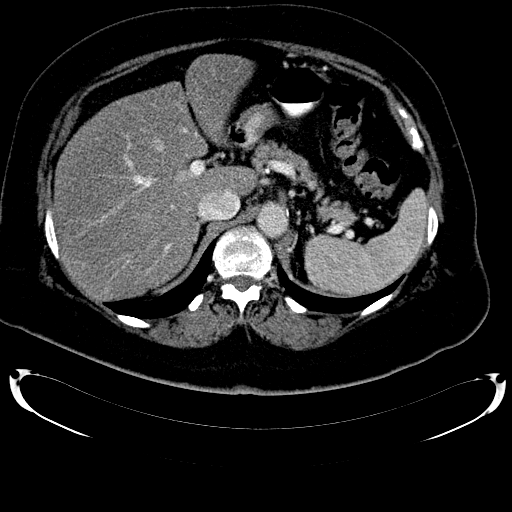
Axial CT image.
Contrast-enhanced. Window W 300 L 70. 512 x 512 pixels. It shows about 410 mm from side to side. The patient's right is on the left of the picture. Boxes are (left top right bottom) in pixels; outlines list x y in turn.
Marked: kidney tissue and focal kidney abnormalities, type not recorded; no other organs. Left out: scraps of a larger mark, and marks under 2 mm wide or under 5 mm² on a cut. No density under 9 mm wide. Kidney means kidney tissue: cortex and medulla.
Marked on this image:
This slice is about 3 cm above the level of the kidney and shows no kidney.